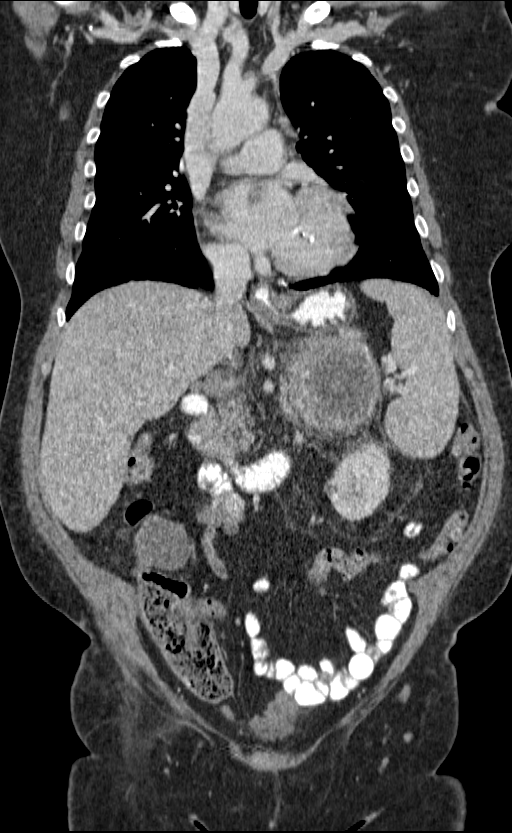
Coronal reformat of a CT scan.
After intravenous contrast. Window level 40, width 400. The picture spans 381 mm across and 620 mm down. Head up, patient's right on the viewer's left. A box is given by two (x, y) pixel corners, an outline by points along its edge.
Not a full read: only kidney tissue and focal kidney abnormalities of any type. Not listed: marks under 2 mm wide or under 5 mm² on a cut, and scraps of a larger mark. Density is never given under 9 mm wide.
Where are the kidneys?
No right kidney on this image. Left kidney (327, 444)-(392, 524).
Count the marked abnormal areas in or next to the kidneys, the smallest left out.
Two.
- Mass next to the left kidney, 80 x 67 mm, outline (311, 337) (356, 339) (367, 349) (374, 361) (377, 395) (374, 400) (372, 409) (366, 421) (356, 427) (354, 431) (351, 433) (346, 433) (339, 437) (342, 439) (326, 439) (323, 437) (319, 429) (311, 423) (308, 423) (302, 417) (290, 395) (290, 376) (293, 374) (292, 371) (296, 363) (295, 357) (297, 351) (302, 339) (309, 339); more likely adrenal than renal; about 40 HU inside.
- The left kidney has a focal abnormality of 11 x 9 mm, medial part, at (323, 483)-(340, 497); mean about 35 HU, darker than the nearby kidney tissue (about 115 HU).